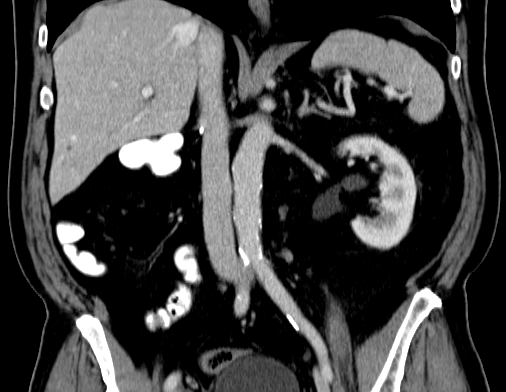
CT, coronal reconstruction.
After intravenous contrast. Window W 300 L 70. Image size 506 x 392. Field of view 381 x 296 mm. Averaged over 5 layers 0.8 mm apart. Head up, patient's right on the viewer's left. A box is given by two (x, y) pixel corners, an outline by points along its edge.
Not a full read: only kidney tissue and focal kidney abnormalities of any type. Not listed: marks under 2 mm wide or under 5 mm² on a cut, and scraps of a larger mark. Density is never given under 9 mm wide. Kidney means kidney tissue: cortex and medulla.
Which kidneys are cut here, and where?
The right kidney is absent. The left renal parenchyma is at (338, 134)-(418, 251).
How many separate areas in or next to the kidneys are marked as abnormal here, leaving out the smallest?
None.
No abnormality is recorded in the left kidney on this cut.